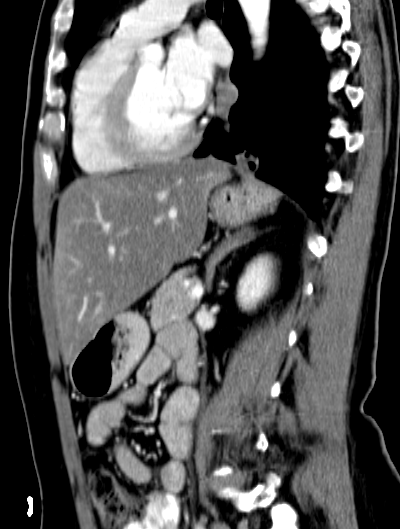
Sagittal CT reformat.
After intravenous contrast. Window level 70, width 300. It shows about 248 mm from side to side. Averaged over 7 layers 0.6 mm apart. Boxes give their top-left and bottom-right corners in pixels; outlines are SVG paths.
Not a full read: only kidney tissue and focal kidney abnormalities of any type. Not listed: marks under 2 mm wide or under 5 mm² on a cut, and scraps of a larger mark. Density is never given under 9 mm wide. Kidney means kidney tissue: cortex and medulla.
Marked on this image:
The left renal parenchyma is at x1=235 y1=255 x2=276 y2=312.
The left kidney shows no marked lesion here.